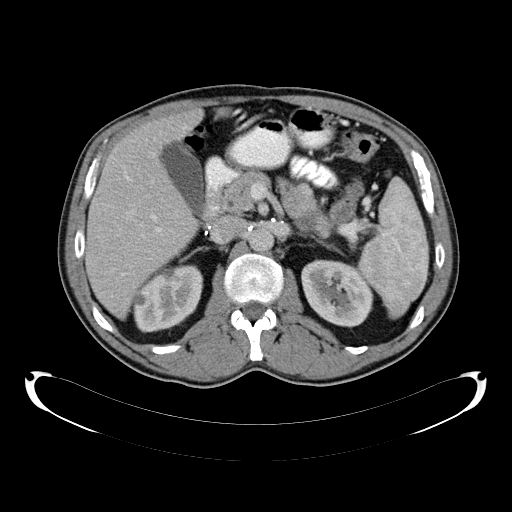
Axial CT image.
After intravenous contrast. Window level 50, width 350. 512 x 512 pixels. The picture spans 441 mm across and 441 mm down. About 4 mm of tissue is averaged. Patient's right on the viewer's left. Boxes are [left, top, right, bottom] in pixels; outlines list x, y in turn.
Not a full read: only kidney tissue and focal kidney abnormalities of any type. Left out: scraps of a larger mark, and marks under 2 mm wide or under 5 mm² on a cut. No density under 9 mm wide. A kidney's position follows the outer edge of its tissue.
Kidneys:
Right kidney tissue: outline [186, 266, 193, 266, 197, 268, 197, 270, 202, 275, 201, 297, 195, 310, 192, 313, 190, 313, 185, 319, 183, 319, 180, 323, 168, 327, 167, 329, 158, 329, 153, 331, 140, 330, 136, 322, 134, 304, 139, 306, 142, 305, 145, 302, 145, 298, 141, 290, 147, 283, 157, 275, 161, 275, 165, 279, 170, 279, 176, 274, 173, 270, 175, 268]; the slice crosses its upper third. Left kidney tissue: [300, 258, 375, 328], cut through its upper third.
The right kidney has a focal lesion of 12 by 10 mm, lateral part, at [132, 291, 146, 307]; mean about 35 HU, hypodense to the adjacent parenchyma (115 HU). The right kidney has a focal lesion of 14 by 10 mm, anterior part, at [158, 267, 177, 280]; average density 40 HU, hypodense to the adjacent parenchyma (110 HU).
No focal lesion is recorded in the left kidney on this cut.